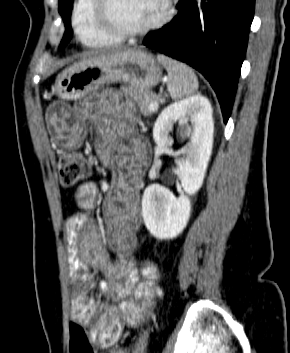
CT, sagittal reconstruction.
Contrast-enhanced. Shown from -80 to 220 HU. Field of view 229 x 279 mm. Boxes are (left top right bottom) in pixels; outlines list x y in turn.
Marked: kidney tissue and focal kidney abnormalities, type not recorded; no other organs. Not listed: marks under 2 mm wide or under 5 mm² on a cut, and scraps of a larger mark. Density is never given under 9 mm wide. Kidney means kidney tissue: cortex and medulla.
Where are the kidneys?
Left kidney tissue: in two parts, outline (150 184 161 184 176 196 183 194 183 196 188 201 188 221 186 223 186 226 177 237 173 237 169 241 164 239 158 239 155 237 151 233 144 220 143 197) and outline (194 95 205 97 211 105 213 123 212 152 200 188 194 193 188 193 184 191 181 185 181 178 176 174 174 167 176 166 175 158 178 157 180 148 185 146 187 143 186 142 181 142 177 140 177 131 179 129 188 129 189 128 184 125 175 125 172 128 172 152 159 151 157 143 154 140 153 129 154 123 158 120 160 114 165 108 171 104 175 104 184 99 189 99).
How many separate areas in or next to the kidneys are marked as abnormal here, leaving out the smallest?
None to list on this cut.